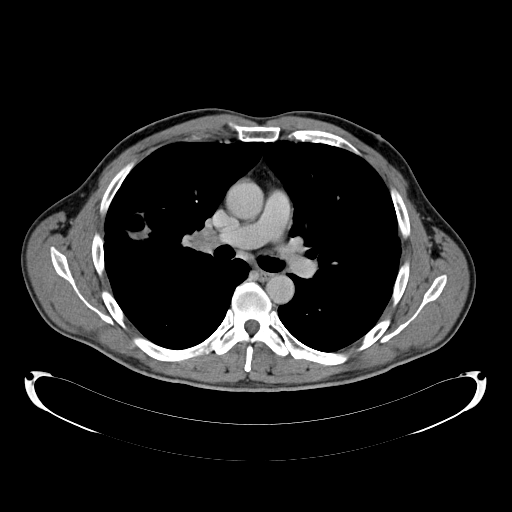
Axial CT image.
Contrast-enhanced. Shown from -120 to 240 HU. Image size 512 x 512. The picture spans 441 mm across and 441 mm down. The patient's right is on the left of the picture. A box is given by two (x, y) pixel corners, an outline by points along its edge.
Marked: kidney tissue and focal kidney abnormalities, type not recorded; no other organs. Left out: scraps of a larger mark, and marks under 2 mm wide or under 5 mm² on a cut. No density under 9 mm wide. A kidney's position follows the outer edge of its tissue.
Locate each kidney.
The slice lies above the level of the kidneys, by about 17 cm; no kidney tissue is cut.
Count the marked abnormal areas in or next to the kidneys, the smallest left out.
None.